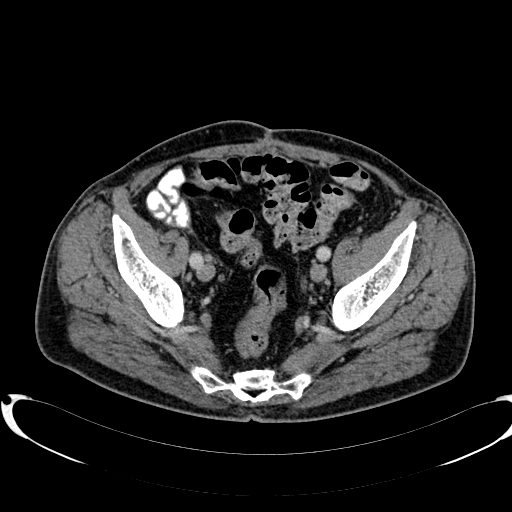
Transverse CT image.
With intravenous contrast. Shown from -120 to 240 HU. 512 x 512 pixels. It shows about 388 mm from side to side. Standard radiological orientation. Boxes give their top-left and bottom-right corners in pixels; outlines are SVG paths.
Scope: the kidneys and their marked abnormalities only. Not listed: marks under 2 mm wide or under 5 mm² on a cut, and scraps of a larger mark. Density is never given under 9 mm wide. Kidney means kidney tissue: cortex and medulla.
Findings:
The slice lies below the level of the kidneys, by about 10 cm; no kidney tissue is cut.